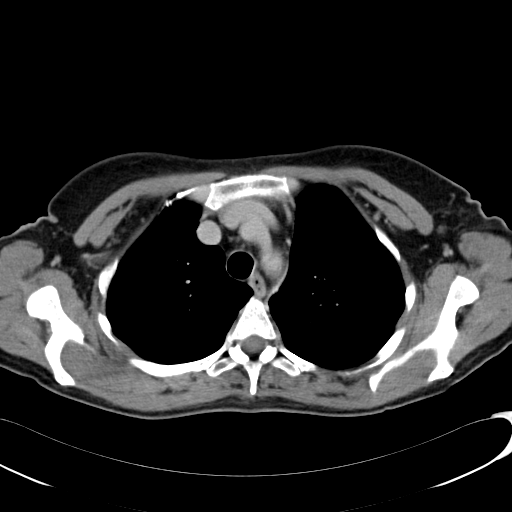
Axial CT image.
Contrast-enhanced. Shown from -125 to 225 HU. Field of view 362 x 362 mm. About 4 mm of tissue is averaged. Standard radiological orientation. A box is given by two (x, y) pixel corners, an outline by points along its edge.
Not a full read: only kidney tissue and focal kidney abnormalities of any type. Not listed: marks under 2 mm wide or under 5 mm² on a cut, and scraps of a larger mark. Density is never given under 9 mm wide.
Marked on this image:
The slice lies above the level of the kidneys, by about 17 cm; no kidney tissue is cut.